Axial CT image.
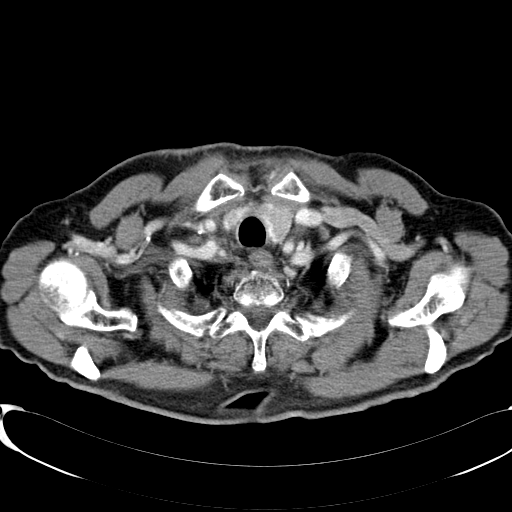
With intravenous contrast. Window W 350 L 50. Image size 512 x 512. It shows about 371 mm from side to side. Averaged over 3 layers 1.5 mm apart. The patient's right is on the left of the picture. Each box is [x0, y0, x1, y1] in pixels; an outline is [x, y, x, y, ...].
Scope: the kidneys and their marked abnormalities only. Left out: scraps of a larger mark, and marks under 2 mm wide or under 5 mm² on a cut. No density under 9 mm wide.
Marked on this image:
The slice lies above the level of the kidneys, by roughly 23 cm; no kidney tissue is cut.